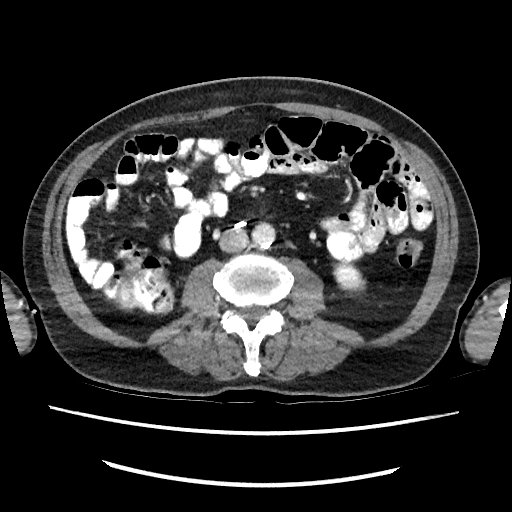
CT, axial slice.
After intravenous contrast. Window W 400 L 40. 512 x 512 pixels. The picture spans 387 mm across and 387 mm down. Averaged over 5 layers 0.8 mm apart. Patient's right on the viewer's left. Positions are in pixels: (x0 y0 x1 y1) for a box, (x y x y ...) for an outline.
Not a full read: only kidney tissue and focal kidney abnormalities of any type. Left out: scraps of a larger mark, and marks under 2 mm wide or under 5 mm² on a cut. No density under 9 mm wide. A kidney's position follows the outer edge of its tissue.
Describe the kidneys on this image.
No right kidney on this image. Left kidney tissue: (333 261 366 292); the slice crosses its lower third.
No focal abnormality is marked in the left kidney on this image.